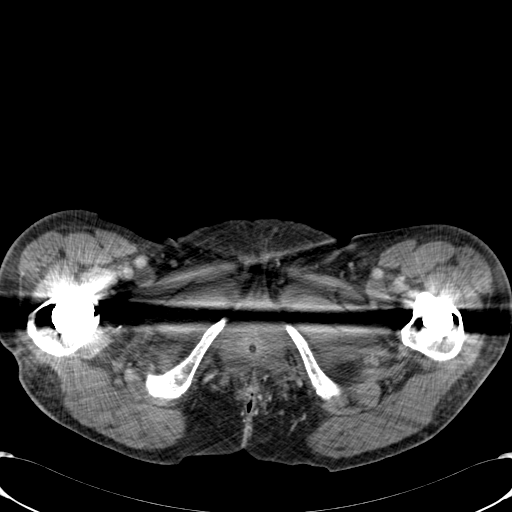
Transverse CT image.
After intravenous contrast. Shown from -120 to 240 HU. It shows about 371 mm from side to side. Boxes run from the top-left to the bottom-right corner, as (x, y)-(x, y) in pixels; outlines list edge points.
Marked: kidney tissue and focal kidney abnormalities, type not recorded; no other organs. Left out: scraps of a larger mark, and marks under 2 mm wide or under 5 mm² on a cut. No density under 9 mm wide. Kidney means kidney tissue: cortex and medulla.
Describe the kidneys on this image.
No kidney is on this slice, which lies about 21 cm below the level of the kidneys.